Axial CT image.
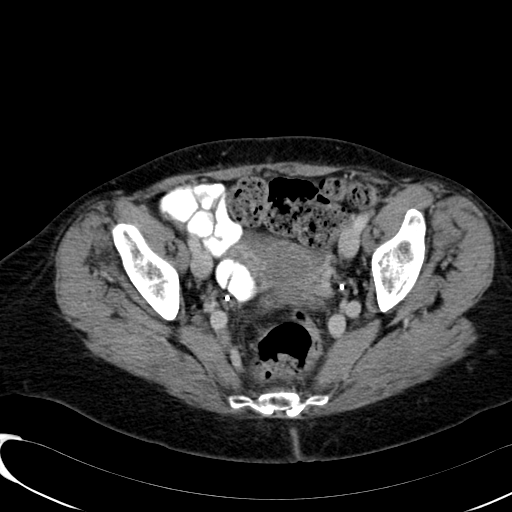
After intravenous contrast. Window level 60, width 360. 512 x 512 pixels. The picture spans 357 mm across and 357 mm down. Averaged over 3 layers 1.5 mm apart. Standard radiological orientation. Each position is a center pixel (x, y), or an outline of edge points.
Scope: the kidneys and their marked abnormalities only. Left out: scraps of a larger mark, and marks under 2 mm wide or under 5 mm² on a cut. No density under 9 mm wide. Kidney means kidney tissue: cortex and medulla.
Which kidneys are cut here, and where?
No kidney is on this slice, which lies about 13 cm below the level of the kidneys.
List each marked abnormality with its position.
None.